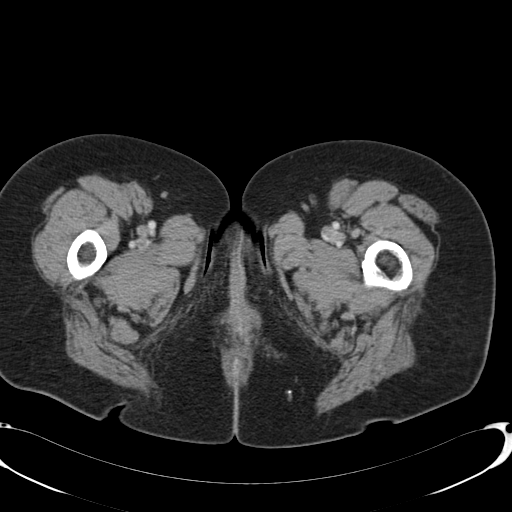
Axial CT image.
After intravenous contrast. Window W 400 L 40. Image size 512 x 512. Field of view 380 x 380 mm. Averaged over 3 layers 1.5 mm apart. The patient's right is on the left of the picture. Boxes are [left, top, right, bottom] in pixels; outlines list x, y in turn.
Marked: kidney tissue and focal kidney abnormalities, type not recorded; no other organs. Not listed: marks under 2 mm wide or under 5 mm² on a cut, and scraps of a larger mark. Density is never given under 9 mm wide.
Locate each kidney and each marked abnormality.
The slice lies below the level of the kidneys, by about 23 cm; no kidney tissue is cut.